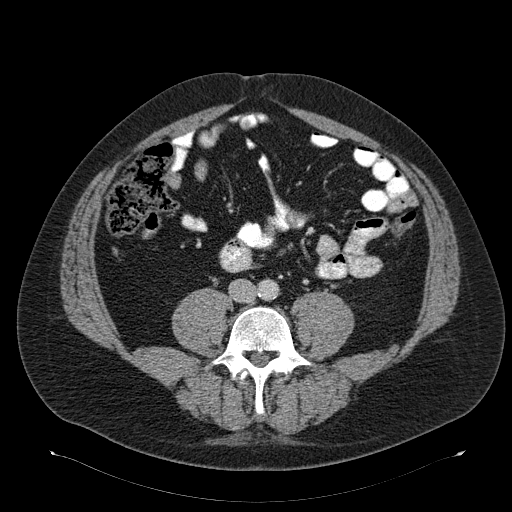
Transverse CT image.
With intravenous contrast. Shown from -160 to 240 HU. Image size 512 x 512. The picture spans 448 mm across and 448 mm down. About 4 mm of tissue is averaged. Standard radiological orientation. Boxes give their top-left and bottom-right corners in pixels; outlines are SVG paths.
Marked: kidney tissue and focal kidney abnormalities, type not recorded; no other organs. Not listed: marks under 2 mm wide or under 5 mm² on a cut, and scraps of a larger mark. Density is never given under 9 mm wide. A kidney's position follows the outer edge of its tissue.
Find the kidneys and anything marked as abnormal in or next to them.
No kidney is on this slice, which lies about 3 cm below the level of the kidneys.